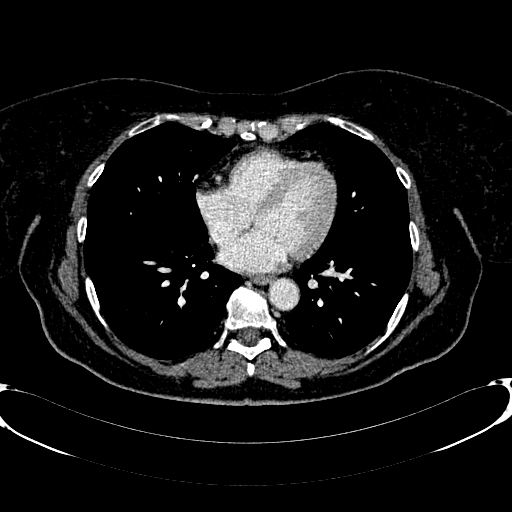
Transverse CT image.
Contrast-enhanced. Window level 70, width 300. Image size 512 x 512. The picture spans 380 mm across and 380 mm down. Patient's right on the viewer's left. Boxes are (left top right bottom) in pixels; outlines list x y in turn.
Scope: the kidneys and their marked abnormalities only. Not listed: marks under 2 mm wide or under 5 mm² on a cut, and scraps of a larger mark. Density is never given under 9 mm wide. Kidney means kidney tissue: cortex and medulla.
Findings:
This slice is roughly 11 cm above the level of the kidney and shows no kidney.